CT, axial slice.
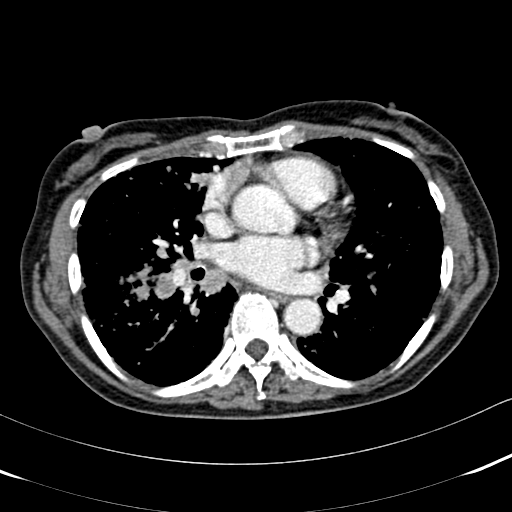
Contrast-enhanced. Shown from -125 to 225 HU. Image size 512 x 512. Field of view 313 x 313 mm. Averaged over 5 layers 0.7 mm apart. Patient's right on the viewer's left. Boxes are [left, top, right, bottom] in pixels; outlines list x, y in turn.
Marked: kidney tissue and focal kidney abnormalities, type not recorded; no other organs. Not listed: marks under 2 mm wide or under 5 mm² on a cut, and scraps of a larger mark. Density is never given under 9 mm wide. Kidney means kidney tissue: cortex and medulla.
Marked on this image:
This slice is about 9 cm above the level of the kidneys and shows no kidney.